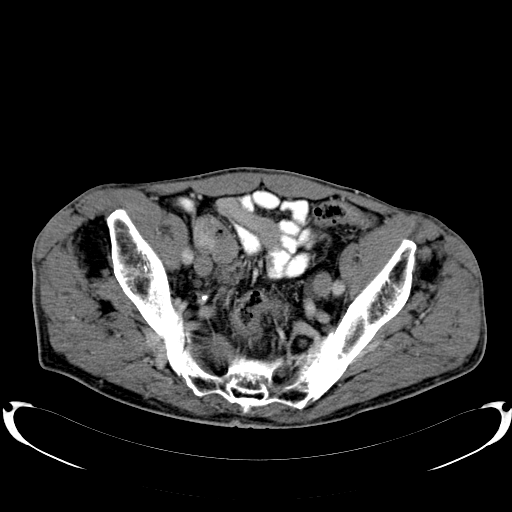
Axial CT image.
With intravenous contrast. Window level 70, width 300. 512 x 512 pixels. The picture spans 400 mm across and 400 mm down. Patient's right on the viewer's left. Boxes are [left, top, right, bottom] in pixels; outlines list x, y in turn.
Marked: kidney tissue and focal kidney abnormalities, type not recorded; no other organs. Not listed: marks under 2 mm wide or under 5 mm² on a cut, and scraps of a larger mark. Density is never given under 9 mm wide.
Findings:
No kidney is on this slice, which lies about 9 cm below the level of the kidneys.